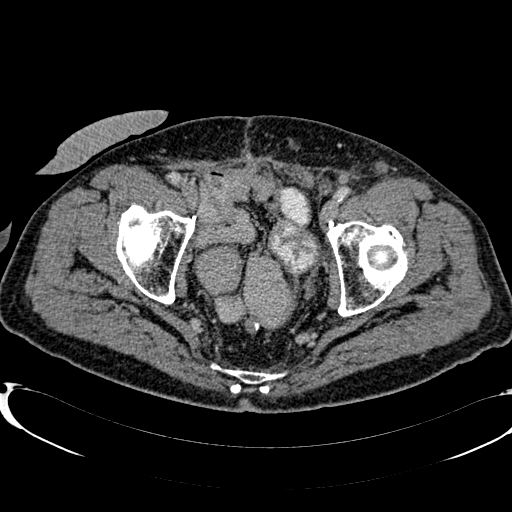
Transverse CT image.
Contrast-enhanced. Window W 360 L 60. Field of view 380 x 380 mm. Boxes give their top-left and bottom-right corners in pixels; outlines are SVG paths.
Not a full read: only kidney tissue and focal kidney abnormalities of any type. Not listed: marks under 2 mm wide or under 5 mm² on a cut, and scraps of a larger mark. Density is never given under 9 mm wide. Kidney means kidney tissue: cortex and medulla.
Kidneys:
The slice lies below the level of the kidney, by roughly 12 cm; no kidney tissue is cut.